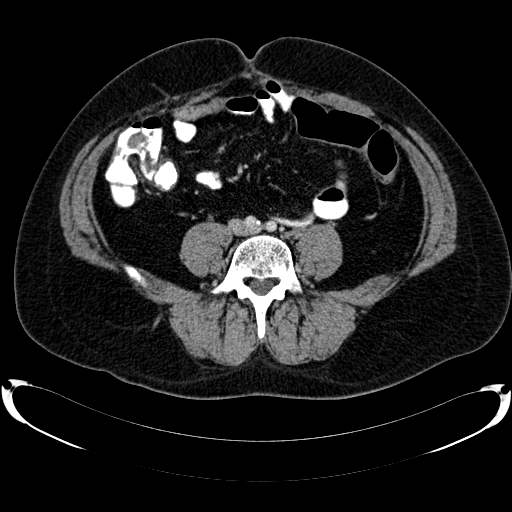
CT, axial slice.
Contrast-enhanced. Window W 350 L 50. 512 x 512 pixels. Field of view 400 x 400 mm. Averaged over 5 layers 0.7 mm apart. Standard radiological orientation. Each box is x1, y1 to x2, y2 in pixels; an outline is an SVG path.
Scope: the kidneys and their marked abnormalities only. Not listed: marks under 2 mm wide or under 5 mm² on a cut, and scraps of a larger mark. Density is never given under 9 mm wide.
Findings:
No kidney is on this slice, which lies roughly 3 cm below the level of the kidneys.